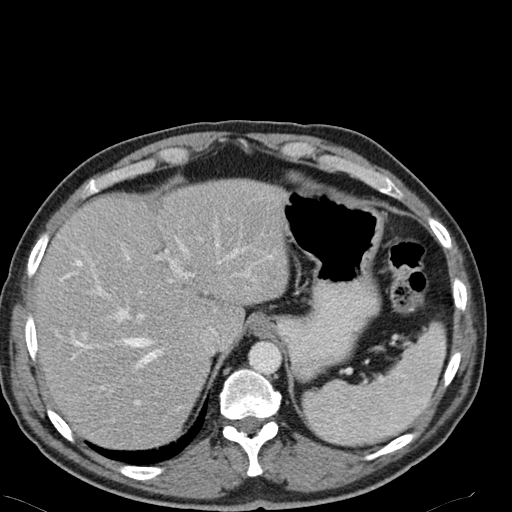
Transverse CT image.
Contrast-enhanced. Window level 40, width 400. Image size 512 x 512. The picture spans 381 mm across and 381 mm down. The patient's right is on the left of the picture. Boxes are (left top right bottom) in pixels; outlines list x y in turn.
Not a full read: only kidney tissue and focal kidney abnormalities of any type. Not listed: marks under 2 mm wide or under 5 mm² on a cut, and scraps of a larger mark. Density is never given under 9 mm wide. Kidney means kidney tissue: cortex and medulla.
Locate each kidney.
The slice lies above the level of the kidneys, by roughly 3 cm; no kidney tissue is cut.
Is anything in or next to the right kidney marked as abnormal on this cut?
No.
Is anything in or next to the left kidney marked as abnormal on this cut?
No.